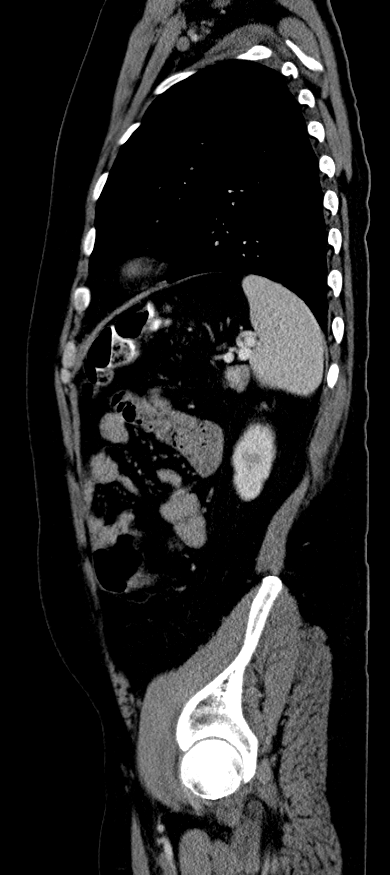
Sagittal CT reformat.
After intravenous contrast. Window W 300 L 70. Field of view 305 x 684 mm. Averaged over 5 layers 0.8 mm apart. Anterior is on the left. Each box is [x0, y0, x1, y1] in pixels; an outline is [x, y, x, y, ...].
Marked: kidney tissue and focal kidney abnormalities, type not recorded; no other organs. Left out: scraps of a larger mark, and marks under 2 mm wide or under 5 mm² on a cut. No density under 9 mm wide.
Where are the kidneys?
Left kidney tissue: outline [257, 422, 264, 423, 273, 430, 276, 438, 276, 456, 269, 477, 264, 483, 259, 495, 255, 499, 246, 501, 241, 499, 238, 495, 233, 483, 235, 471, 232, 464, 232, 456, 234, 448, 241, 440, 245, 431].
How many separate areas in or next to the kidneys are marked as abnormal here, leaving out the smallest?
None.
No focal abnormality is marked in the left kidney on this image.